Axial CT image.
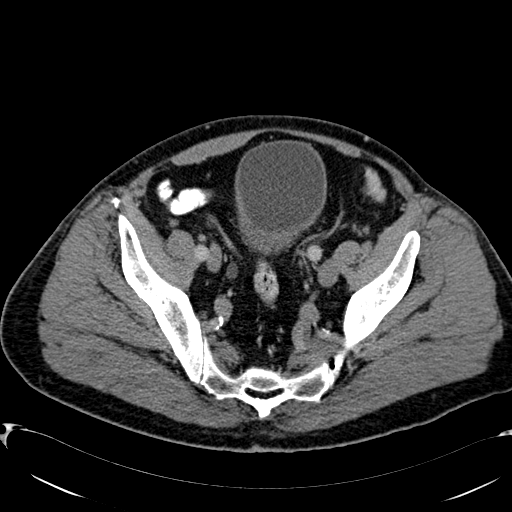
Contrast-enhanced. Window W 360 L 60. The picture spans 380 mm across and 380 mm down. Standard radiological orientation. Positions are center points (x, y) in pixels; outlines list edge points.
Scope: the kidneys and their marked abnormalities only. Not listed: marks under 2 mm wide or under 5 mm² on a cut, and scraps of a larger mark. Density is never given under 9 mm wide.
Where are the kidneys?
The slice lies below the level of the kidney, by roughly 12 cm; no kidney tissue is cut.
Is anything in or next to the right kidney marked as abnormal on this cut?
No.
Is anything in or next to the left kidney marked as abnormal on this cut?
No.